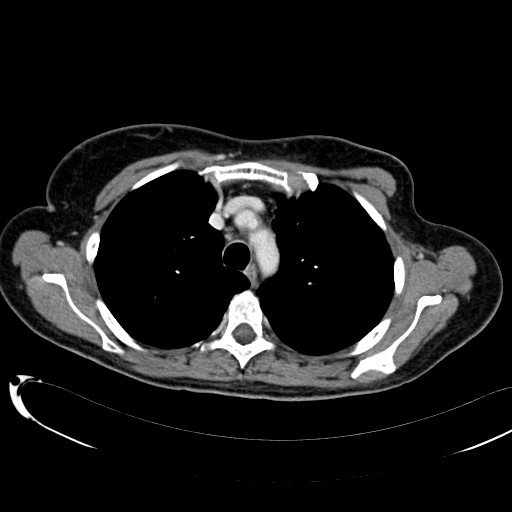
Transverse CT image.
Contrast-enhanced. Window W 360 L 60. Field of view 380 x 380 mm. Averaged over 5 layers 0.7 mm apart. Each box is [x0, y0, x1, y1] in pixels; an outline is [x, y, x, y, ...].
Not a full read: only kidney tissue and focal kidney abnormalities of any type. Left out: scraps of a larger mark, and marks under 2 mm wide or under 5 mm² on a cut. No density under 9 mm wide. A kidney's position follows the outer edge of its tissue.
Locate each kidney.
The slice lies above the level of the kidneys, by roughly 19 cm; no kidney tissue is cut.
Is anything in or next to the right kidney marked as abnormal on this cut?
No.
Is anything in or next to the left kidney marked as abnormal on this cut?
No.